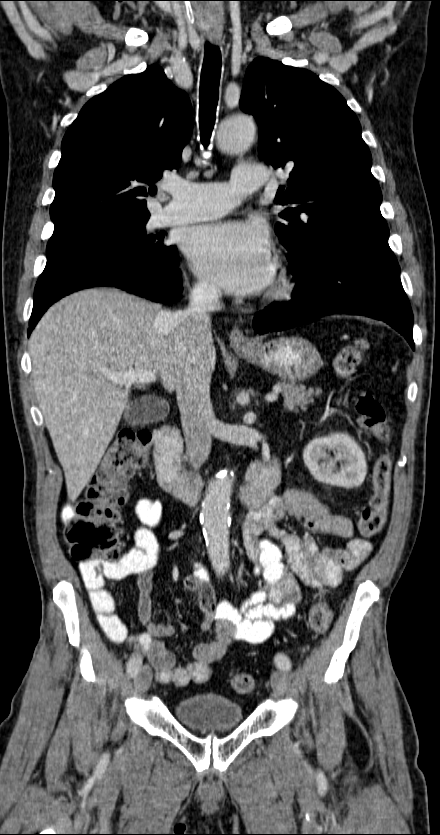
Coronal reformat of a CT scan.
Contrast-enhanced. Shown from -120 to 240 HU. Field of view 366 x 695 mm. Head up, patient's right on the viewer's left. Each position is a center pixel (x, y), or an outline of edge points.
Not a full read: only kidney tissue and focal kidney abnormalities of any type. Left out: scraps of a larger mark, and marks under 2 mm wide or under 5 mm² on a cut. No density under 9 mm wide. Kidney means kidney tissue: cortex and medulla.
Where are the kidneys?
No right kidney on this image. Left kidney tissue: outline (334, 433) (344, 433) (353, 438) (362, 449) (366, 460) (366, 472) (363, 483) (357, 485) (353, 489) (343, 489) (341, 487) (336, 487) (334, 485) (322, 483) (310, 474) (303, 458) (304, 449) (314, 440) (324, 434).
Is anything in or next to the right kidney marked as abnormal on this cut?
No.
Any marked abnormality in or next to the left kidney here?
No. No focal abnormality is marked in the left kidney on this image.